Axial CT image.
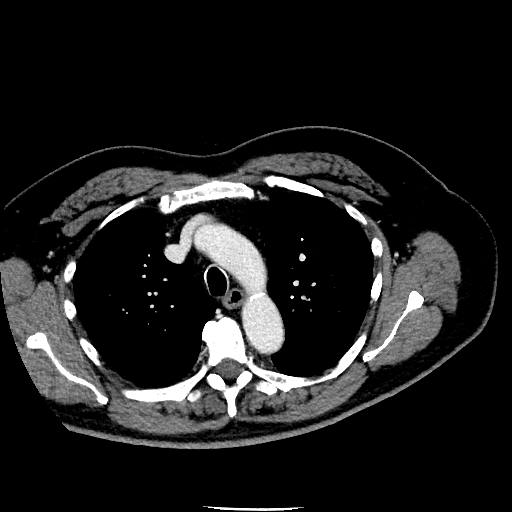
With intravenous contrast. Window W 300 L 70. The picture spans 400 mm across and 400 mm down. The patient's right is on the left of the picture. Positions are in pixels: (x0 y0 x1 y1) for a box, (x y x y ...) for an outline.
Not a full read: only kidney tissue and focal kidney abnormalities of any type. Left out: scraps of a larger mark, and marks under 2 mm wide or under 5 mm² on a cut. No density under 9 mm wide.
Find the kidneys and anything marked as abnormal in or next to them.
No kidney is on this slice, which lies about 17 cm above the level of the kidney.